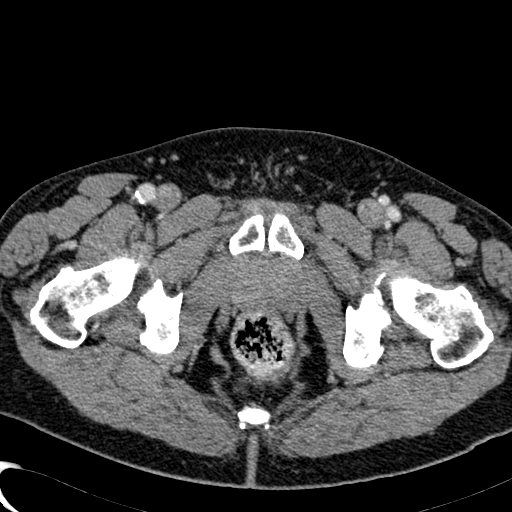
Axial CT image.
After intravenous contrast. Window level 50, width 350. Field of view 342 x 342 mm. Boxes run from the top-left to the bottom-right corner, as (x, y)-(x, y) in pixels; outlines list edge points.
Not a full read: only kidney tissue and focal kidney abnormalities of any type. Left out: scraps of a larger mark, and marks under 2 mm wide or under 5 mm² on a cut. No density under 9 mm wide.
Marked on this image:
No kidney is on this slice, which lies about 17 cm below the level of the kidneys.